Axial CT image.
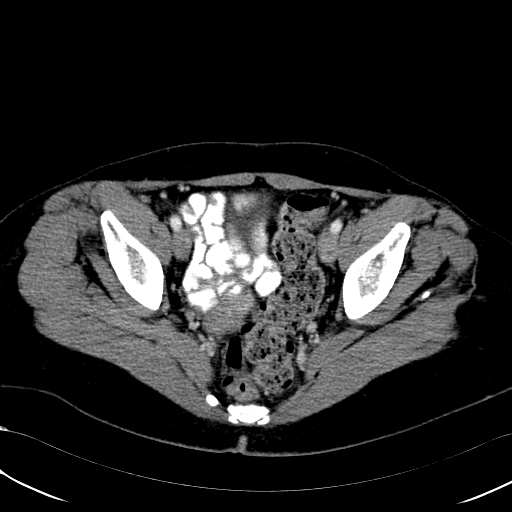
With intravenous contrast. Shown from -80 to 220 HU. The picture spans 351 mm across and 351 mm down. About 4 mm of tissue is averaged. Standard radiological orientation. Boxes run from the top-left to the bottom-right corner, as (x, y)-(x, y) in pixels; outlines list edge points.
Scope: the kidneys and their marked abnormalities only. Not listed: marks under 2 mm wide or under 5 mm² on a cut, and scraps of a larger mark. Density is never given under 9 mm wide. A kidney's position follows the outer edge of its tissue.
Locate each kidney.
This slice is roughly 14 cm below the level of the kidneys and shows no kidney.
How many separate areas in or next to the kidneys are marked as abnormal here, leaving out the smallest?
None.